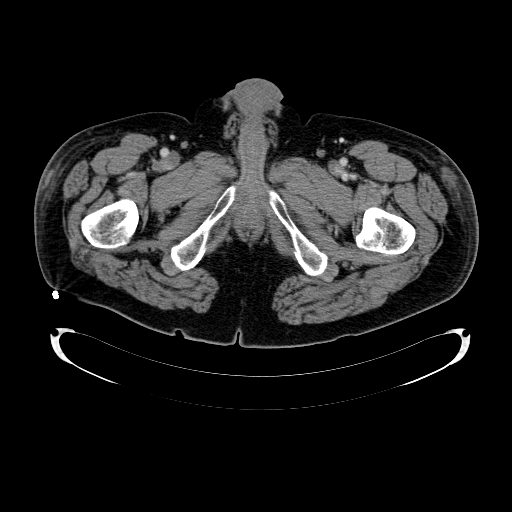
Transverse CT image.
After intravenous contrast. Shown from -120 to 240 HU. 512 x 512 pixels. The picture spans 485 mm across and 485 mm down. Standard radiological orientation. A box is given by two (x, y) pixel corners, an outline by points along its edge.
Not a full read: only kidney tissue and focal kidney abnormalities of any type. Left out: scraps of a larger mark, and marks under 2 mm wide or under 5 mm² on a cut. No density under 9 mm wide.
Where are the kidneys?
No kidney is on this slice, which lies about 21 cm below the level of the kidneys.
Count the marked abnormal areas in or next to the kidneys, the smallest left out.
None.